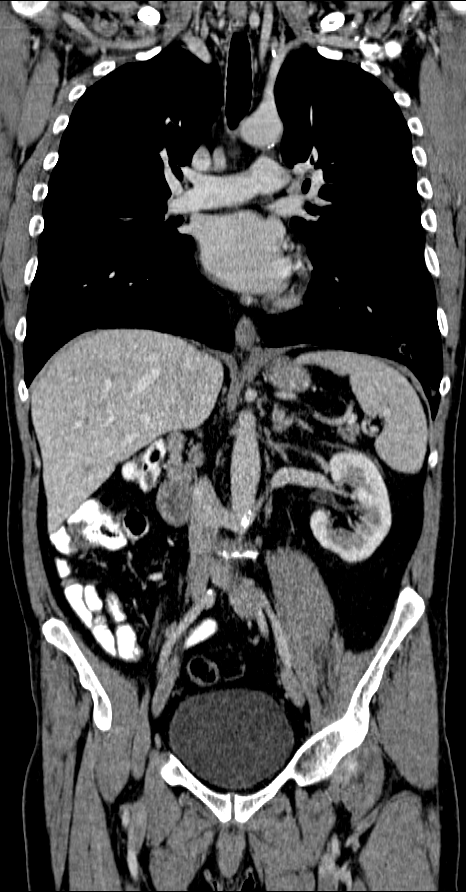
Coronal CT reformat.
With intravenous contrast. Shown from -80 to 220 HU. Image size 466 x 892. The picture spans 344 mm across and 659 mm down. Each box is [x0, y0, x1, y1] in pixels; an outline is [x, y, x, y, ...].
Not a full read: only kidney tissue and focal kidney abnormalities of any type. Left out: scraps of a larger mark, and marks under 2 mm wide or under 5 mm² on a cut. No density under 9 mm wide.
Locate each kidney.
The right kidney is not seen on this cut. Left kidney tissue: outline [340, 451, 357, 451, 363, 455, 367, 455, 376, 464, 378, 470, 383, 476, 389, 501, 391, 504, 392, 522, 391, 528, 387, 536, 383, 542, 378, 546, 377, 549, 365, 561, 361, 561, 353, 565, 343, 561, 335, 553, 332, 553, 324, 548, 313, 536, 312, 529, 309, 524, 314, 510, 325, 510, 332, 520, 332, 525, 343, 532, 349, 532, 360, 521, 360, 511, 357, 506, 354, 491, 349, 488, 346, 488, 339, 492, 332, 479, 330, 471, 330, 459, 333, 455].
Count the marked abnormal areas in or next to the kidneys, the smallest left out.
None.
The left kidney shows no marked lesion here.